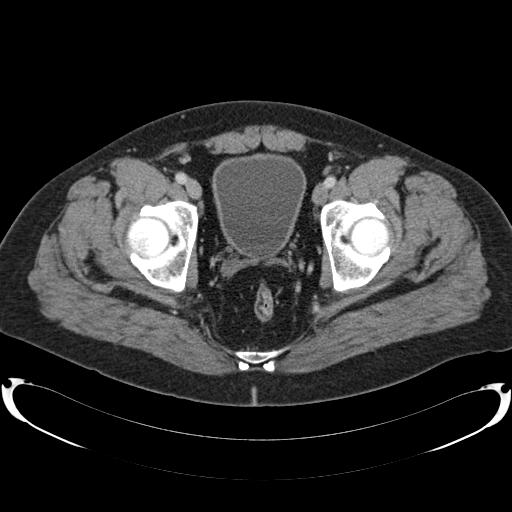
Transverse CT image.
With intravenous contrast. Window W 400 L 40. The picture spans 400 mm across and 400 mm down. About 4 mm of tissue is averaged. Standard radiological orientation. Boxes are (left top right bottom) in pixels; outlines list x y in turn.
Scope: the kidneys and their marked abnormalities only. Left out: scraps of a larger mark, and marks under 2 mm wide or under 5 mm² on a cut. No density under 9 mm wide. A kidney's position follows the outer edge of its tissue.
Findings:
The slice lies below the level of the kidneys, by roughly 17 cm; no kidney tissue is cut.